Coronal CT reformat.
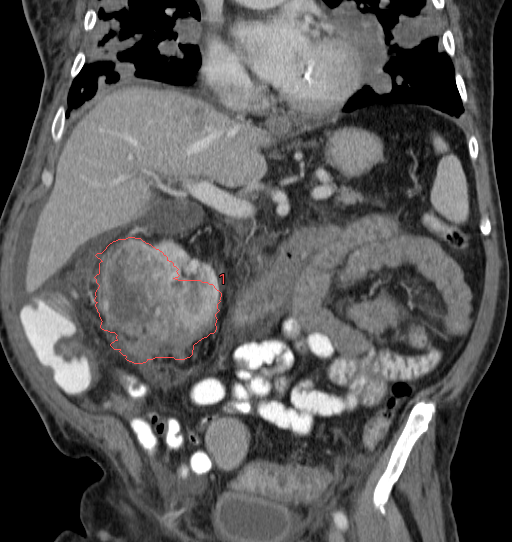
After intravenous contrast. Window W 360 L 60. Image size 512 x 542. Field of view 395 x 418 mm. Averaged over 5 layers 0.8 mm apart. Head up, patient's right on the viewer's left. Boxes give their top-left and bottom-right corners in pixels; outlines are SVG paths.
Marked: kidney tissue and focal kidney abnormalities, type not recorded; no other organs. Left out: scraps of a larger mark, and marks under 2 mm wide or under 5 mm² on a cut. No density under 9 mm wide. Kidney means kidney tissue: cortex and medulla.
Right kidney tissue: outline M164 241H170L178 244L189 255L205 262L213 268L216 271L220 292H217L211 286L207 284H202L200 282H177L171 280L172 277L177 275L175 271L176 270L170 263L166 262V259L163 256H161L159 252L145 243L152 242L157 244Z. No left kidney on this image.
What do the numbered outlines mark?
1. Focal abnormality of the right kidney, 107 mm, average density 55 HU, lower than the kidney tissue beside it (about 85 HU).